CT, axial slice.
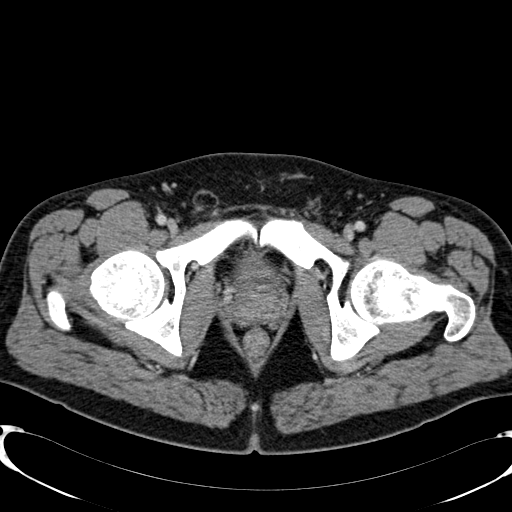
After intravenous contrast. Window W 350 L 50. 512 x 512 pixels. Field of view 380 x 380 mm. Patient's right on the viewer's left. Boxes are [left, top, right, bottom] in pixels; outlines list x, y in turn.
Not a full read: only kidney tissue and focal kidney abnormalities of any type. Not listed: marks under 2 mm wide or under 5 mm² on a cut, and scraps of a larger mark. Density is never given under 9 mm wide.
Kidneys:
This slice is about 23 cm below the level of the kidneys and shows no kidney.